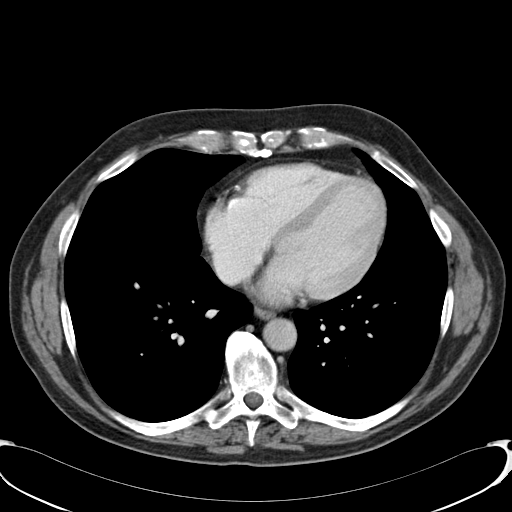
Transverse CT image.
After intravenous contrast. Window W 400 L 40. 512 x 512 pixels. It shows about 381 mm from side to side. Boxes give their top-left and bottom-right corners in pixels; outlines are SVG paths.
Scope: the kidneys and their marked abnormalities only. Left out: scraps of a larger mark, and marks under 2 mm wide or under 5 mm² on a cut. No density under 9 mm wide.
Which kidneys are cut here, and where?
No kidney is on this slice, which lies roughly 11 cm above the level of the kidneys.
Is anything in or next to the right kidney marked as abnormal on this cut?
No.
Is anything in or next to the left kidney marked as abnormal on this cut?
No.